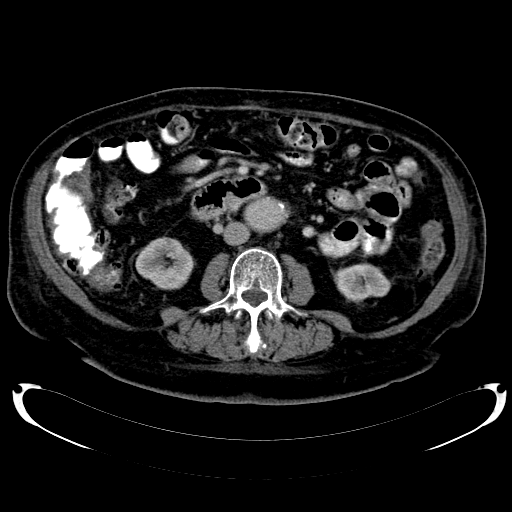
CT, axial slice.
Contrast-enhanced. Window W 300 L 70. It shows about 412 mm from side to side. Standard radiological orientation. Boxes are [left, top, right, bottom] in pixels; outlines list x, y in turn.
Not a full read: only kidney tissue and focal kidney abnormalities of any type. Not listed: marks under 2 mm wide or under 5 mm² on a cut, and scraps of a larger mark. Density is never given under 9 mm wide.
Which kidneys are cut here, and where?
Right kidney tissue: [134, 235, 195, 292], at the level of its lower pole. Left kidney [332, 261, 393, 304], at the level of its lower pole.
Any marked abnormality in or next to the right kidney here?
None to list on this cut.
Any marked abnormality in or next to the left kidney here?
None to list on this cut.